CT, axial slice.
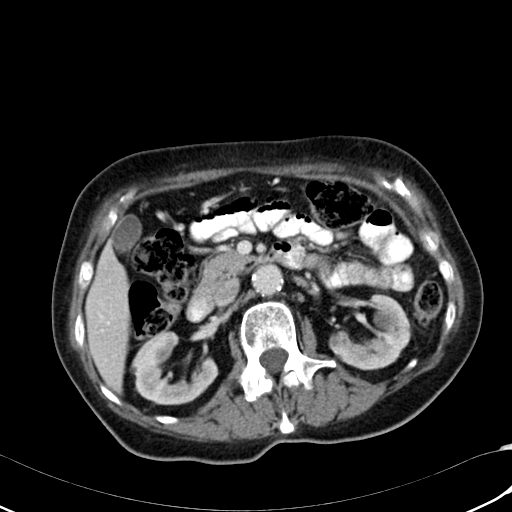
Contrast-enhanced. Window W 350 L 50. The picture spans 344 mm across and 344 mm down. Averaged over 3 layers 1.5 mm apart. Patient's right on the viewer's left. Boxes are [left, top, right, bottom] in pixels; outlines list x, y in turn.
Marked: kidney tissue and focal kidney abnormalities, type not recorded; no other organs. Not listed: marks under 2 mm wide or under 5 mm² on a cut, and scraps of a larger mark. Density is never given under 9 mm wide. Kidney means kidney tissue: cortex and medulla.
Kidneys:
Right kidney tissue: [131, 331, 220, 407]. Left kidney tissue: outline [374, 295, 390, 296, 402, 307, 410, 323, 409, 331, 411, 332, 411, 338, 406, 347, 403, 349, 400, 356, 391, 365, 380, 369, 354, 368, 353, 366, 344, 363, 342, 357, 338, 354, 333, 353, 330, 346, 334, 346, 338, 342, 340, 337, 339, 332, 346, 333, 345, 335, 351, 341, 360, 344, 362, 342, 372, 341, 375, 338, 378, 330, 386, 328, 387, 322, 389, 320, 389, 316, 375, 313, 374, 309, 369, 305, 369, 301], at the level of its mid portion.
Right renal focal abnormality, at [131, 366, 137, 375]; smaller than 5 mm in this plane. Left renal focal abnormality, at [327, 333, 341, 347]; only its edge is cut here. Focal abnormality of the left kidney, medial part, 5 mm, at [334, 353, 343, 361]. Focal abnormality of the left kidney, anterior part, 12 mm, at [372, 313, 390, 330]; attenuation near 30 HU, lower than the kidney tissue beside it (about 95 HU). Focal abnormality of the left kidney, at [408, 326, 413, 333]; seen only at its margin on this cut.